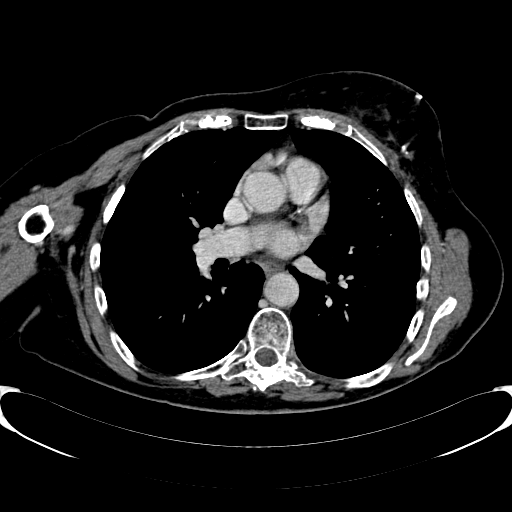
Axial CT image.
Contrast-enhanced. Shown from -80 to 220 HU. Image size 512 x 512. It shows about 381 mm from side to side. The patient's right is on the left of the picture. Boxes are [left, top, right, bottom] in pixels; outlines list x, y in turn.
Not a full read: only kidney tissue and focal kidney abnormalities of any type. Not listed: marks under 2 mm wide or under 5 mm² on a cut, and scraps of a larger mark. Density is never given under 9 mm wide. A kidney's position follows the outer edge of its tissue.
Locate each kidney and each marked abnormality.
No kidney is on this slice, which lies roughly 9 cm above the level of the kidneys.